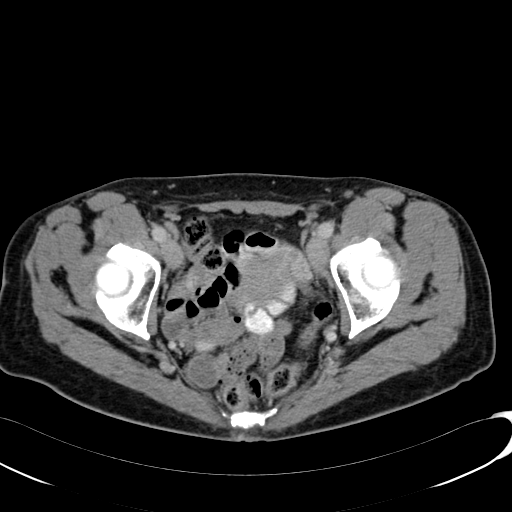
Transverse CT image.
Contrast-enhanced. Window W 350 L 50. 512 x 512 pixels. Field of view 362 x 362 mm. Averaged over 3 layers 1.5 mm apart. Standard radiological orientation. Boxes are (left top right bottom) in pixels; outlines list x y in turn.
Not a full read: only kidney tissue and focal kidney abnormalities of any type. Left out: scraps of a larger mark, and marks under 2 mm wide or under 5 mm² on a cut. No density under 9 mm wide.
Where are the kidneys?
No kidney is on this slice, which lies about 17 cm below the level of the kidneys.
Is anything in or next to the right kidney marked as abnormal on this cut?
No.
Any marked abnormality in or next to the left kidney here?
No.